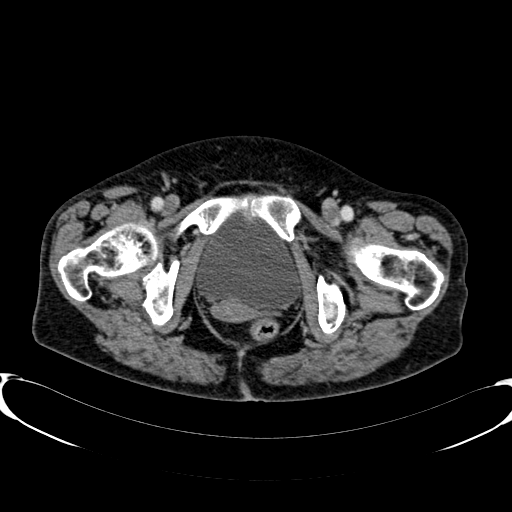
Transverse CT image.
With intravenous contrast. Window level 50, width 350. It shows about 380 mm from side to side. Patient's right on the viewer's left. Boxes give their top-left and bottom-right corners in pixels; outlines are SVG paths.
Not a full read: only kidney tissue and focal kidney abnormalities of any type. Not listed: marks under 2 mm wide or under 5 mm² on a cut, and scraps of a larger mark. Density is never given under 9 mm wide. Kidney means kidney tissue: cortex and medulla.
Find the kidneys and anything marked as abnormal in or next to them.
This slice is roughly 15 cm below the level of the kidney and shows no kidney.